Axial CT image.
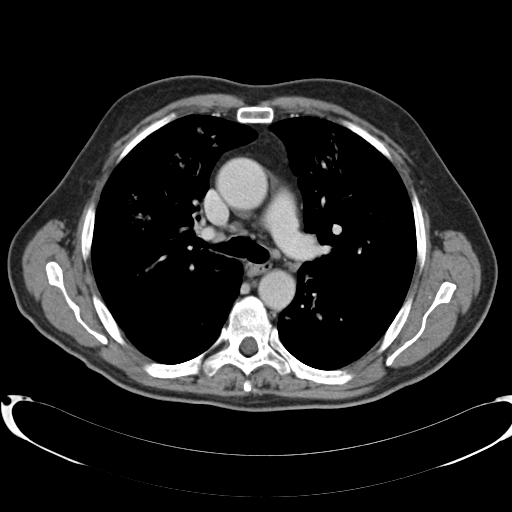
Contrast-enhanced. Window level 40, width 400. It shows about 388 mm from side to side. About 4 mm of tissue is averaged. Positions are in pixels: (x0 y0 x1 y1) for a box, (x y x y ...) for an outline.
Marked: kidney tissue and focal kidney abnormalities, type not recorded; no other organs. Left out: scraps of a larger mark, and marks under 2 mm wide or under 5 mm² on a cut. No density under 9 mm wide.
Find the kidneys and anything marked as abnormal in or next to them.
This slice is about 19 cm above the level of the kidneys and shows no kidney.